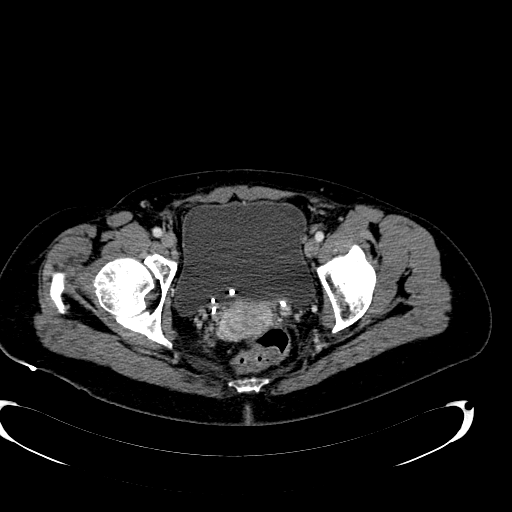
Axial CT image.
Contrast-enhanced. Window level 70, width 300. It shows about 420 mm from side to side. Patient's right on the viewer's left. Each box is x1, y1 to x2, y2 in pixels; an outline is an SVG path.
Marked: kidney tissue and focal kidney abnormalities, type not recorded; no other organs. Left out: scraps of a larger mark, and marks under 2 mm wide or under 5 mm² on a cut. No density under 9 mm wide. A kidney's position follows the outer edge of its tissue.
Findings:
No kidney is on this slice, which lies about 17 cm below the level of the kidneys.